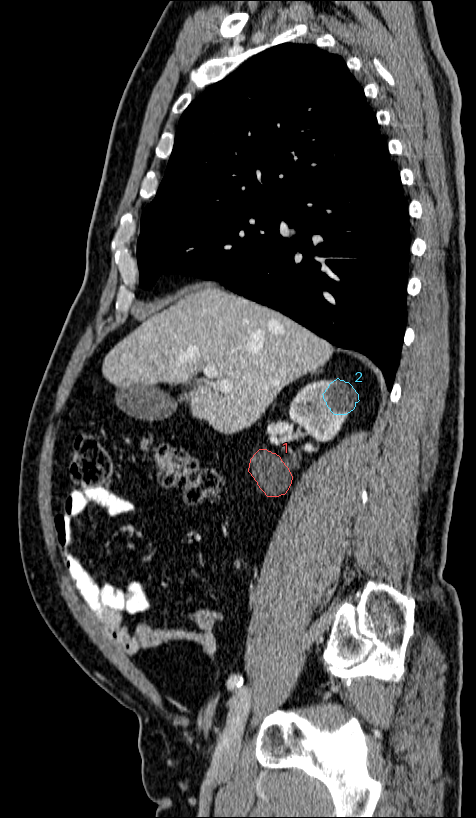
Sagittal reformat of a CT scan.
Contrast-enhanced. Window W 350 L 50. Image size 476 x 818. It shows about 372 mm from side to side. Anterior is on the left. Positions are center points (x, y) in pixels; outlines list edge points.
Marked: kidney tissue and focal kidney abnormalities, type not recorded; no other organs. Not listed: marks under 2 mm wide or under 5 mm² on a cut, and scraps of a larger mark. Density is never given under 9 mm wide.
Right kidney tissue: outline (311, 382) (333, 382) (325, 395) (325, 397) (329, 405) (332, 407) (334, 412) (350, 411) (348, 417) (341, 426) (337, 436) (335, 436) (328, 442) (318, 442) (310, 436) (308, 436) (306, 430) (293, 419) (290, 418) (289, 411) (293, 399) (305, 386).
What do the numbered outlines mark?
1. The right kidney has an abnormality of 3.8 x 2.6 cm, lower pole, about 10 HU inside.
2. The right kidney has an abnormality of 2.7 x 2.6 cm, posterior upper pole, about 5 HU inside, lower than the kidney tissue beside it (about 90 HU).